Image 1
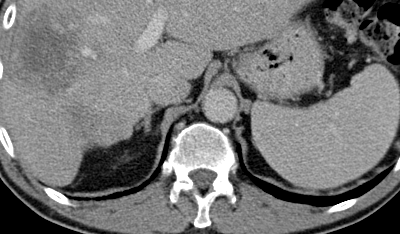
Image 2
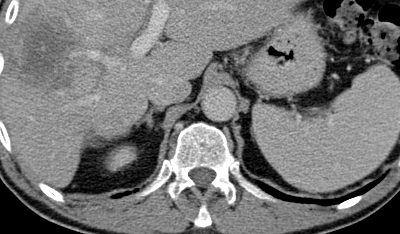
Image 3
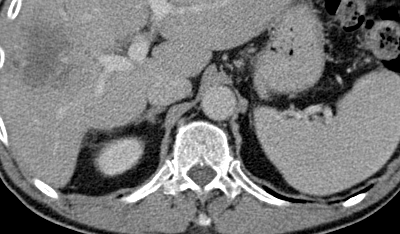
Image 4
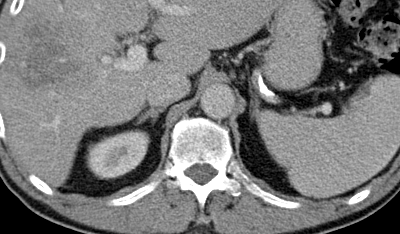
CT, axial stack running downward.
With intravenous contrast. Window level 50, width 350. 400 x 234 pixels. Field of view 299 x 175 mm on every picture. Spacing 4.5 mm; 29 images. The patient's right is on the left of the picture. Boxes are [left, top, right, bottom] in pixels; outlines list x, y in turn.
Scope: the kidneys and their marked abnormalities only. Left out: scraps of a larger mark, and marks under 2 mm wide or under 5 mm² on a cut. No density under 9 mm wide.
The right kidney comes into view on image 2. On image 3, right kidney [95, 135, 145, 177]. No lesion is marked on images 1 to 4.
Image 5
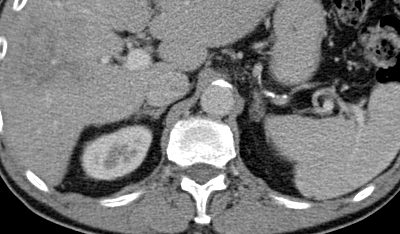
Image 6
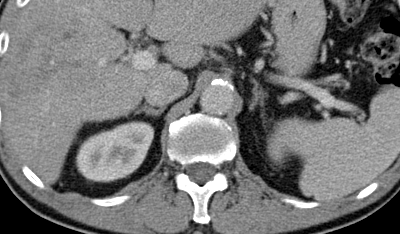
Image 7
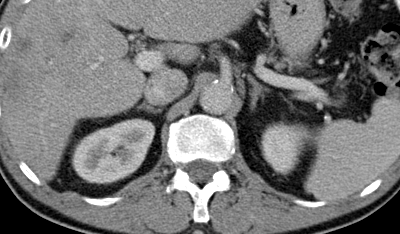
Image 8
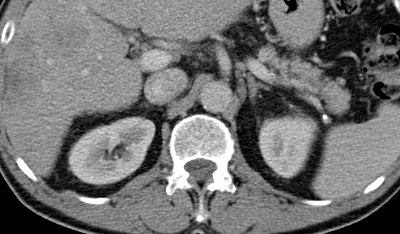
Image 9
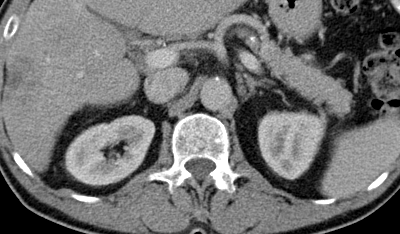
Left kidney: first seen on image 6. Image 6: right kidney [76, 121, 156, 183] and left kidney [267, 134, 286, 164]. Images 5 to 9: no lesion recorded.
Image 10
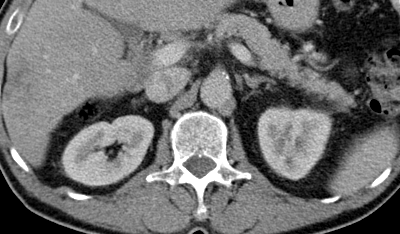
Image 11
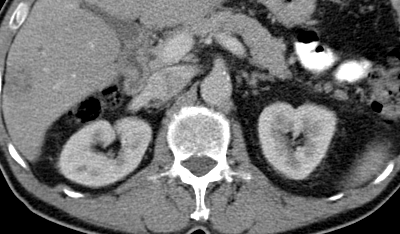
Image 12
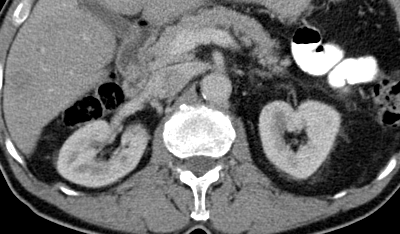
On image 12, right kidney [55, 118, 150, 189] and left kidney [257, 98, 342, 180]. No lesion is marked on images 10 to 12.
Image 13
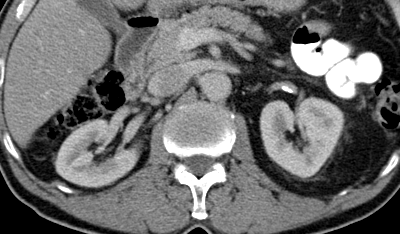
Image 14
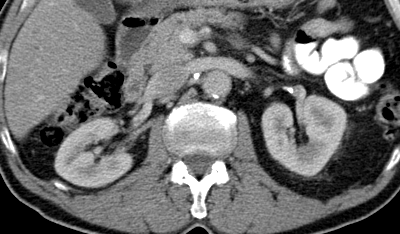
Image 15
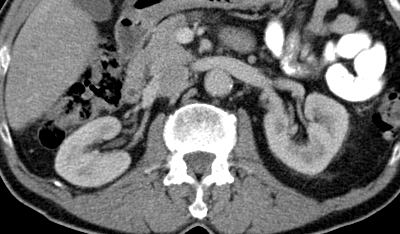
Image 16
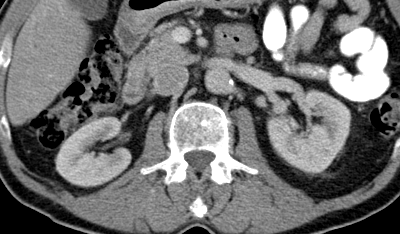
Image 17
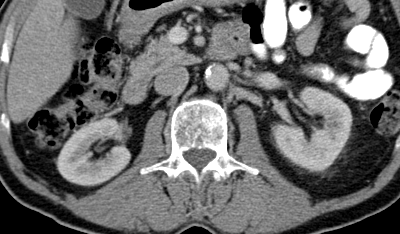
Image 14: right kidney [53, 115, 136, 190] and left kidney [260, 94, 348, 177]. Images 13 to 17: no lesion recorded.
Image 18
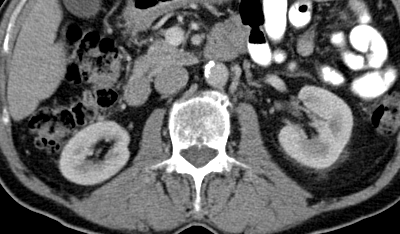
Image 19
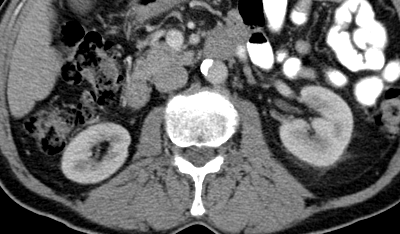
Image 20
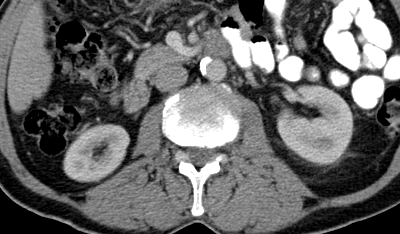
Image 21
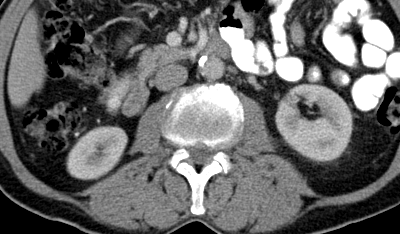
On image 18, right kidney [58, 120, 132, 187] and left kidney [276, 84, 355, 170]. Images 18 to 21: no lesion recorded.
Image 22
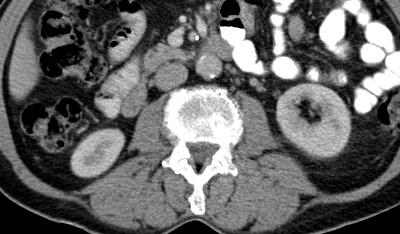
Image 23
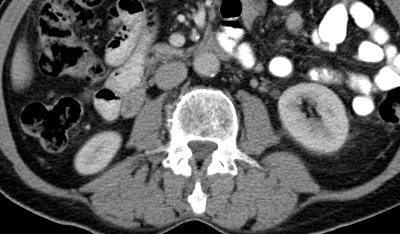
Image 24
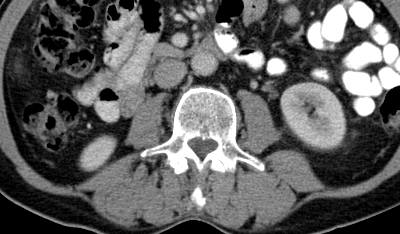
On image 22, right kidney [69, 127, 127, 179] and left kidney [274, 81, 353, 160]. Images 22 to 24: no lesion recorded.
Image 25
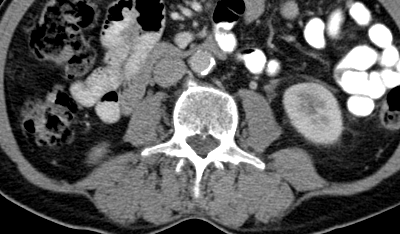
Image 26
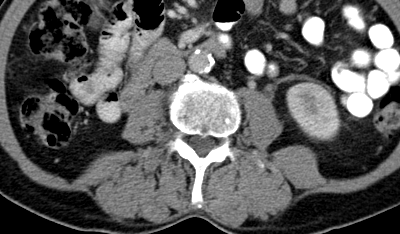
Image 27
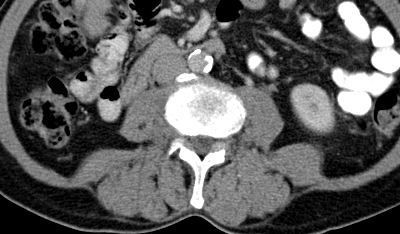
Image 26: left kidney [285, 81, 340, 140]. Images 25 to 27: no lesion recorded. The right kidney ends on image 25.
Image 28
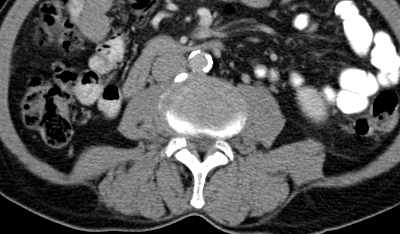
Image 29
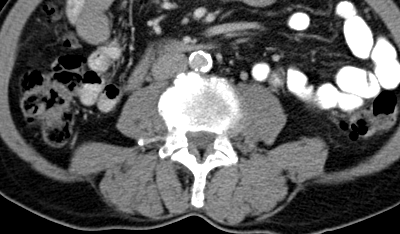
On image 28, left kidney [296, 85, 329, 124]. Images 28 to 29: no lesion recorded. Left kidney: last seen on image 28.
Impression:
Right kidney: about 11 cm long, about 160 mL of kidney tissue, no marked lesions.
The left kidney measures about 11.5 cm from pole to pole (tissue volume about 180 mL), with no marked lesions.